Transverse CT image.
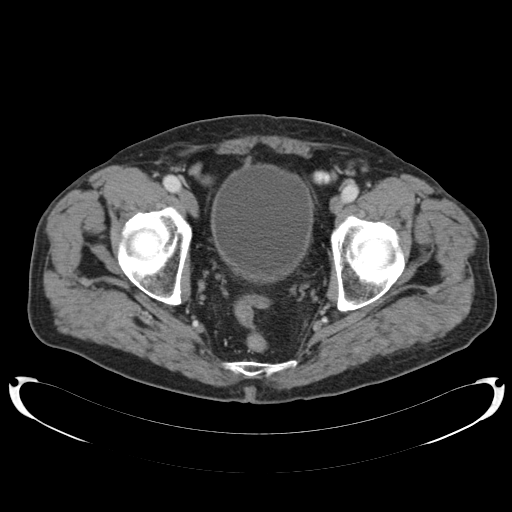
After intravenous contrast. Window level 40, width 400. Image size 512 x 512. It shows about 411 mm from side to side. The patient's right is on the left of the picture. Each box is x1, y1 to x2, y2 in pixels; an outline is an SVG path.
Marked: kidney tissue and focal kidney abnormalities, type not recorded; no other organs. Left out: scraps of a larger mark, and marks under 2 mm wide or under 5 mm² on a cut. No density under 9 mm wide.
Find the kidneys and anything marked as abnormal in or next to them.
The slice lies below the level of the kidneys, by roughly 13 cm; no kidney tissue is cut.